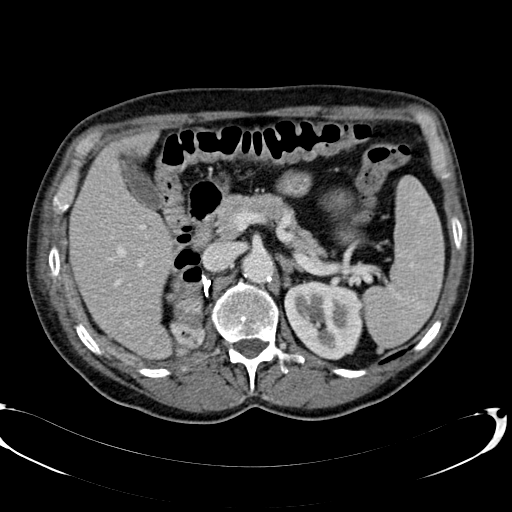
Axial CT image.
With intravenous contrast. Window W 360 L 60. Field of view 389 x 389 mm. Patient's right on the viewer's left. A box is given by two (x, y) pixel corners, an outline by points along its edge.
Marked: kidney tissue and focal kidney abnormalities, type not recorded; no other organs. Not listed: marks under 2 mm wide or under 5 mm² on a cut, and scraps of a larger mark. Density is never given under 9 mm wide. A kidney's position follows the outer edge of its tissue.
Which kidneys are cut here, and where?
The right renal fossa holds no kidney. Left kidney (282, 280)-(364, 362); the slice crosses its upper pole.
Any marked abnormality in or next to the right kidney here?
No.
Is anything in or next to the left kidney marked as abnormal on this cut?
Yes. The left kidney has a focal lesion of 6 x 4 mm, lateral part, at (358, 309)-(364, 319).